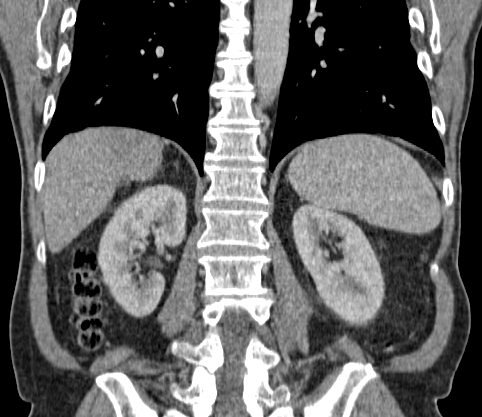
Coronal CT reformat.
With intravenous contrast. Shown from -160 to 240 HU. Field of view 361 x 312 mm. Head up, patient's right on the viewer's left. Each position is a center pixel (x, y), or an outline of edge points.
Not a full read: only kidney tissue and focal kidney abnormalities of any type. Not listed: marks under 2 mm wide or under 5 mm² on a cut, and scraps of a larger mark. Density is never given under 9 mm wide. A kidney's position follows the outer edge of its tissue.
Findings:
Right kidney tissue: outline (157, 184) (166, 184) (172, 186) (183, 193) (184, 199) (186, 201) (185, 237) (180, 245) (176, 245) (174, 247) (169, 247) (165, 243) (156, 243) (152, 231) (150, 231) (148, 235) (143, 239) (133, 240) (141, 241) (141, 245) (135, 252) (135, 256) (132, 258) (132, 264) (129, 268) (129, 271) (133, 275) (132, 277) (136, 281) (138, 279) (147, 279) (149, 278) (140, 275) (144, 275) (146, 273) (161, 273) (165, 281) (164, 291) (158, 305) (144, 317) (133, 317) (122, 309) (113, 292) (108, 287) (102, 273) (102, 268) (98, 257) (98, 249) (101, 244) (104, 229) (118, 207) (133, 193) (146, 190). Left kidney tissue: outline (304, 205) (314, 205) (323, 209) (327, 209) (345, 215) (362, 229) (374, 254) (379, 261) (380, 274) (383, 279) (383, 286) (385, 289) (381, 303) (375, 315) (370, 321) (367, 321) (365, 323) (354, 323) (352, 321) (349, 321) (342, 317) (321, 298) (312, 276) (304, 265) (298, 253) (297, 244) (293, 235) (294, 215) (297, 209).
No focal abnormality is recorded in either kidney on this cut.